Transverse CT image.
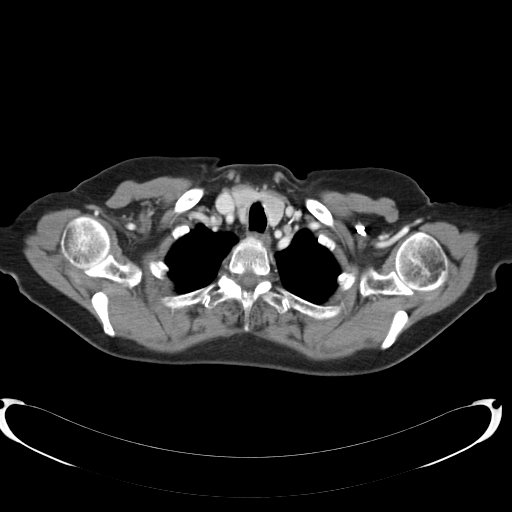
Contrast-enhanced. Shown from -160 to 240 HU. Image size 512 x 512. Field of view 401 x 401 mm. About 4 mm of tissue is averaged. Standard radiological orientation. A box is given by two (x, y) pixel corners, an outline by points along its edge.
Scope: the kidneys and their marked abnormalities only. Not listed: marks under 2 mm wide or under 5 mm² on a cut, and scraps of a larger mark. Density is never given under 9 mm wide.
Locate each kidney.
This slice is about 22 cm above the level of the kidneys and shows no kidney.
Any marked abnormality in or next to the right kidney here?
No.
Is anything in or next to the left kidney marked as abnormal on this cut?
No.